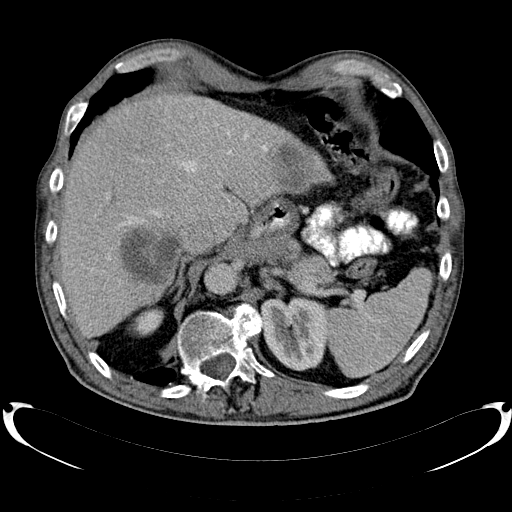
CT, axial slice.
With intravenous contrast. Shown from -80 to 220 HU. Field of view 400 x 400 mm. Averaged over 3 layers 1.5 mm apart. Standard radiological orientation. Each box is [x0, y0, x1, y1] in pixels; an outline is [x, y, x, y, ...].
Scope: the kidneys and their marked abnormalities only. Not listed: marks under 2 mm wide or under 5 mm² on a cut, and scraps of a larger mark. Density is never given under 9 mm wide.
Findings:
Right kidney tissue: [126, 309, 165, 336], cut through its upper pole. The left renal parenchyma is at [259, 296, 328, 373]; the slice crosses its upper pole.
No focal abnormality is marked in either kidney on this image.